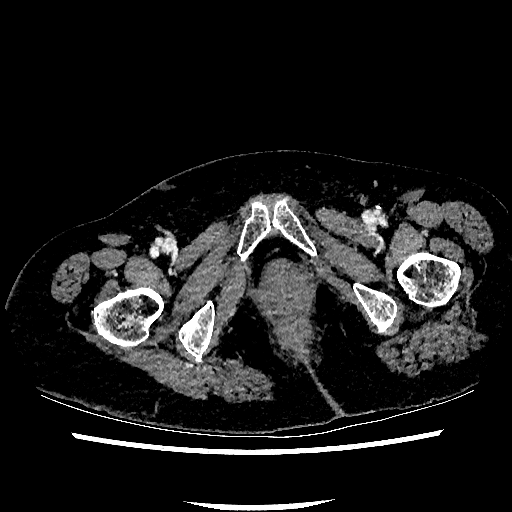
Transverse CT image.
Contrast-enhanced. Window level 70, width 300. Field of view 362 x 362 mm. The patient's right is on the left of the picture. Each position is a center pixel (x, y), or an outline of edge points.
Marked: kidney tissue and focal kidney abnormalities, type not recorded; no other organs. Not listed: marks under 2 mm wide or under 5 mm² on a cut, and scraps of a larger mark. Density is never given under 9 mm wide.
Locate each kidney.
This slice is about 19 cm below the level of the kidneys and shows no kidney.
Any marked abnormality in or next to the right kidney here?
No.
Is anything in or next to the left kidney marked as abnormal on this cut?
No.